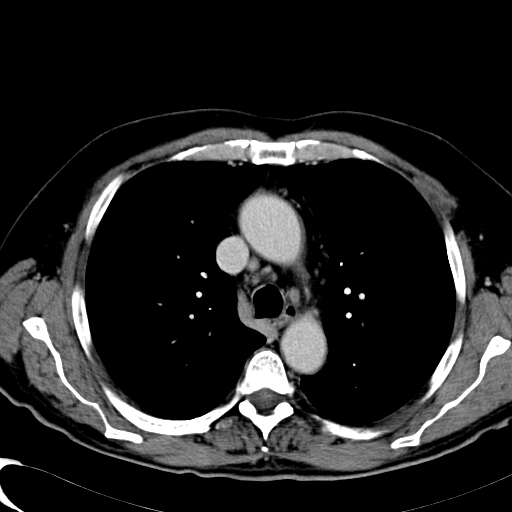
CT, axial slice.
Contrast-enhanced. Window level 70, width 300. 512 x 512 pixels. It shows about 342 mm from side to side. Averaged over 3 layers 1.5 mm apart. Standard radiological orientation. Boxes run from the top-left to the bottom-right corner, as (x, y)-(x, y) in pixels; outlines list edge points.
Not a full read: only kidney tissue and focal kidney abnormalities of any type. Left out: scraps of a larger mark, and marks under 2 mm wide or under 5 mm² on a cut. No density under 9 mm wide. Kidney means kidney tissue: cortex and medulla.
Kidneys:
This slice is about 18 cm above the level of the kidneys and shows no kidney.